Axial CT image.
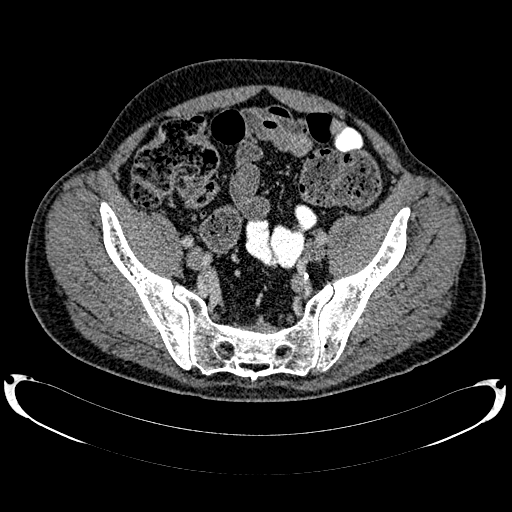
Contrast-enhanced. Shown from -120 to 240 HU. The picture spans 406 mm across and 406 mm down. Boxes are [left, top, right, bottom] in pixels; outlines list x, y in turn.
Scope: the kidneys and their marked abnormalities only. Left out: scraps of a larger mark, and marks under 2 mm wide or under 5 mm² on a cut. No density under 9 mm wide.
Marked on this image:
This slice is about 11 cm below the level of the kidneys and shows no kidney.